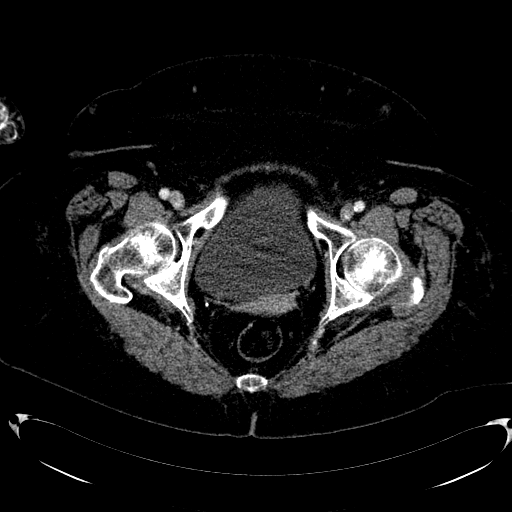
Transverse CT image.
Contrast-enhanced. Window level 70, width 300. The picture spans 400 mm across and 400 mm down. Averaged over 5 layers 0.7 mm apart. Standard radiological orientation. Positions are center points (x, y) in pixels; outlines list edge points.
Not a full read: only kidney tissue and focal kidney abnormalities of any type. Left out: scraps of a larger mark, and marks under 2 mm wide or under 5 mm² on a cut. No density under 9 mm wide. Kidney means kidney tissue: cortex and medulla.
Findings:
This slice is about 13 cm below the level of the kidneys and shows no kidney.